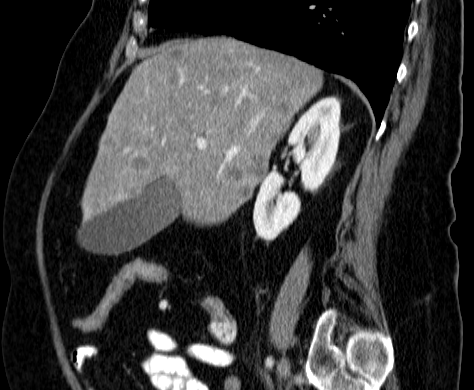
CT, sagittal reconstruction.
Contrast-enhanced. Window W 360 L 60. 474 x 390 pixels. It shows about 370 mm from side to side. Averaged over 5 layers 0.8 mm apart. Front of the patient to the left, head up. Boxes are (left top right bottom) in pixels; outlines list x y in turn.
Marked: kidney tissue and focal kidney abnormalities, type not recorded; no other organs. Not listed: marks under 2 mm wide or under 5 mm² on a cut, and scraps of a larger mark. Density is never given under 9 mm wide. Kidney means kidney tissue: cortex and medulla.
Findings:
Right kidney tissue: in two parts, outline (273 172 278 173 283 177 280 187 280 193 284 194 286 192 294 192 300 202 300 210 297 217 287 228 275 239 266 241 258 236 256 232 253 221 253 212 261 187 266 177) and outline (327 96 332 96 335 98 340 105 340 132 337 157 335 160 334 168 324 183 316 190 311 190 307 188 302 182 301 168 294 157 295 147 289 143 289 137 301 118 320 100).
No focal lesion is recorded in the right kidney on this cut.